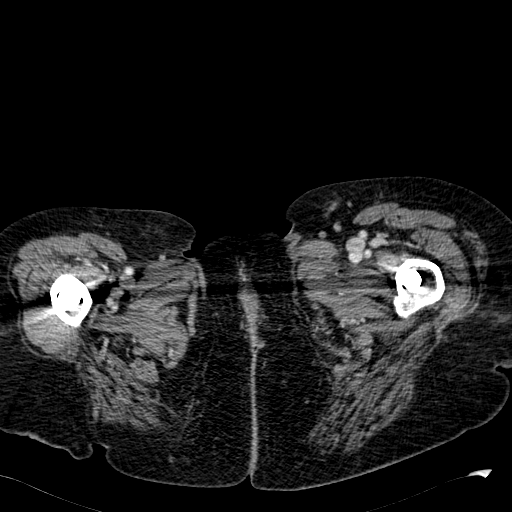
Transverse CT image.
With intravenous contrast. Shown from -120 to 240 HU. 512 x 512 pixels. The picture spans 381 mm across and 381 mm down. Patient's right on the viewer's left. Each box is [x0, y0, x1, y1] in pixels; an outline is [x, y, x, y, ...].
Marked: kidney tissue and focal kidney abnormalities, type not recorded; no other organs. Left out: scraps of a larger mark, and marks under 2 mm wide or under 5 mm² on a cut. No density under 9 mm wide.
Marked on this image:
This slice is about 22 cm below the level of the kidneys and shows no kidney.